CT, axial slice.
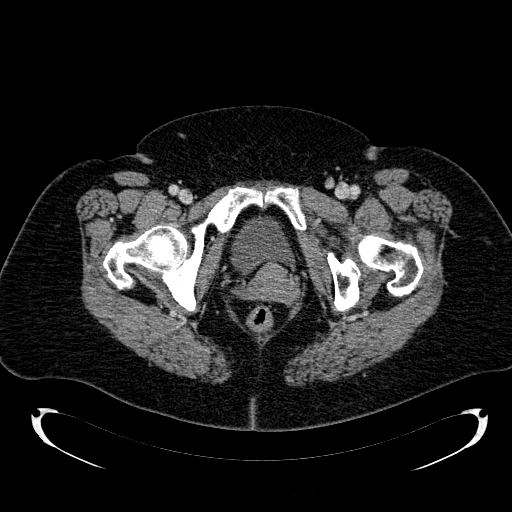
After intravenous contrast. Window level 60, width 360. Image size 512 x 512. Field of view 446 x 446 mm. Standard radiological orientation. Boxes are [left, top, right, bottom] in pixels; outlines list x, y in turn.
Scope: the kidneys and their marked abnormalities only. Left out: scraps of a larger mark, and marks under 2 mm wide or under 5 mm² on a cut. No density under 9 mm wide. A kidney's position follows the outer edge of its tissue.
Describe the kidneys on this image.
The slice lies below the level of the kidneys, by about 17 cm; no kidney tissue is cut.